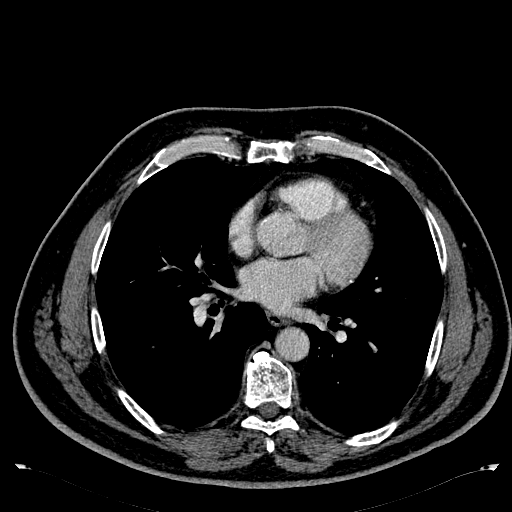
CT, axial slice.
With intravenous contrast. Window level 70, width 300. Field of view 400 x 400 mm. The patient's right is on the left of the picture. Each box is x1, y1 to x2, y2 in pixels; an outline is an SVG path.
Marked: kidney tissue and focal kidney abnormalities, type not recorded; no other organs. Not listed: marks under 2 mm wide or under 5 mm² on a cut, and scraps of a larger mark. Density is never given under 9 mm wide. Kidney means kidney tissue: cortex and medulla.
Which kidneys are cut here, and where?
No kidney is on this slice, which lies about 12 cm above the level of the kidneys.
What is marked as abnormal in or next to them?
None.